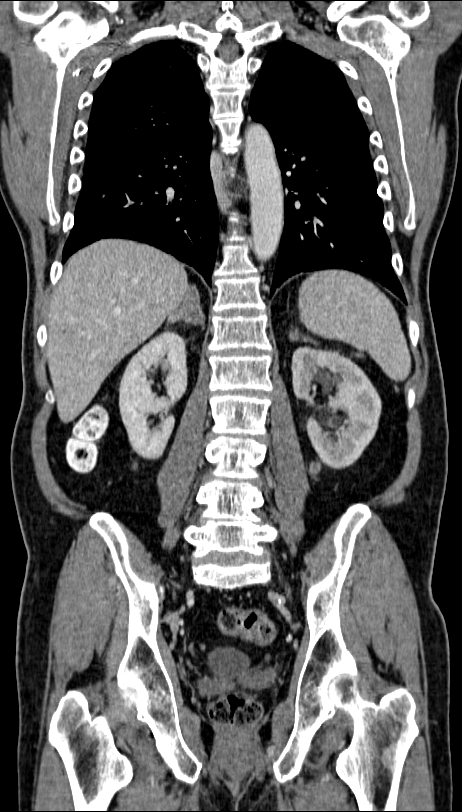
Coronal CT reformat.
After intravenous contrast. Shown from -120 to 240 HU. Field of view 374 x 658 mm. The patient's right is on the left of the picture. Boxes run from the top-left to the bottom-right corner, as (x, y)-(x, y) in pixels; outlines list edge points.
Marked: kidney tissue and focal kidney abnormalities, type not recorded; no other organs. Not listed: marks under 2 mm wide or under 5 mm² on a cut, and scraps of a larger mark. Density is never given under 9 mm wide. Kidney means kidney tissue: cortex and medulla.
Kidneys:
Right kidney (117, 329)-(189, 461). The left renal parenchyma is at (290, 346)-(384, 472).
No lesion is recorded in the right kidney on this cut.